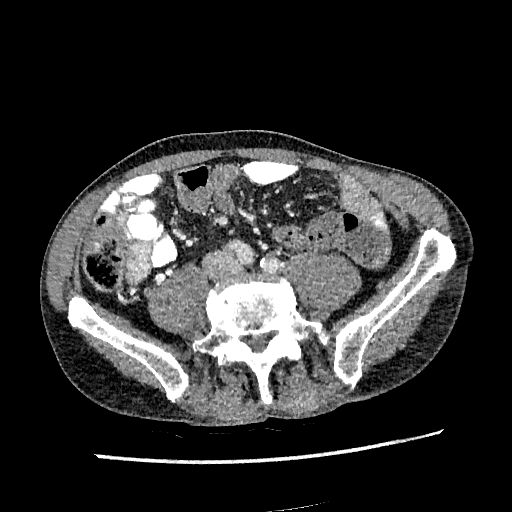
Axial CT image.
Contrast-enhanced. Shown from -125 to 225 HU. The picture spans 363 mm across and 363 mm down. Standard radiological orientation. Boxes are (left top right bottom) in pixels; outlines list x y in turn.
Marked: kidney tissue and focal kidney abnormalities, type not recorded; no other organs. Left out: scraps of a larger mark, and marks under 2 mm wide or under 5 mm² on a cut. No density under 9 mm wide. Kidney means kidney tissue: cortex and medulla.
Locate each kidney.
No kidney is on this slice, which lies less than 3 cm below the level of the kidneys.
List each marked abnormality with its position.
None.